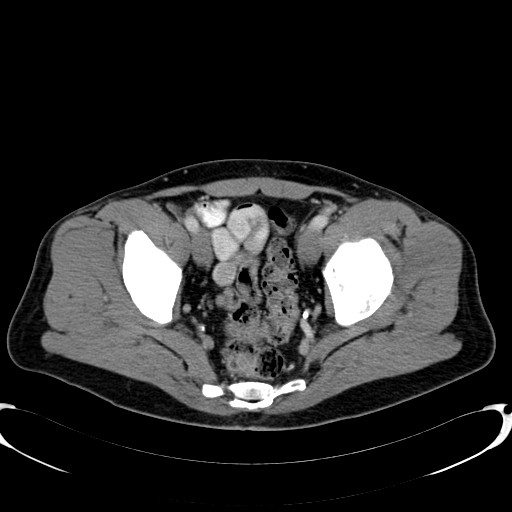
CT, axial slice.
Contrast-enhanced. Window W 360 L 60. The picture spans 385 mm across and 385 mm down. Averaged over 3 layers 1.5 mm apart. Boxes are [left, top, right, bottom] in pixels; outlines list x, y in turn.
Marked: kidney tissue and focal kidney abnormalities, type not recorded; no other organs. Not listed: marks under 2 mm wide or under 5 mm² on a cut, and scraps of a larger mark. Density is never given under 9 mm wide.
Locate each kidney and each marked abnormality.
This slice is about 13 cm below the level of the kidneys and shows no kidney.